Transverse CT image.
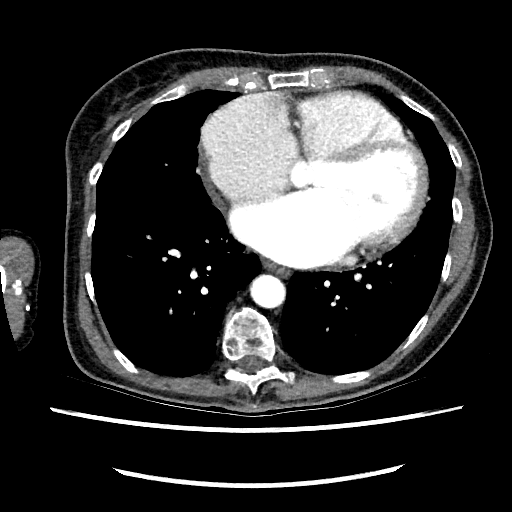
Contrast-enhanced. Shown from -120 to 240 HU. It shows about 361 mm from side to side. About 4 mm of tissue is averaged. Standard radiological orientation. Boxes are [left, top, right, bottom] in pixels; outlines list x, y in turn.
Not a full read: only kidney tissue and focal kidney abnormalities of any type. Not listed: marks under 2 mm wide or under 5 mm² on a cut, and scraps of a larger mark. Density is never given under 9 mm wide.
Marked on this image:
The slice lies above the level of the kidneys, by about 5 cm; no kidney tissue is cut.